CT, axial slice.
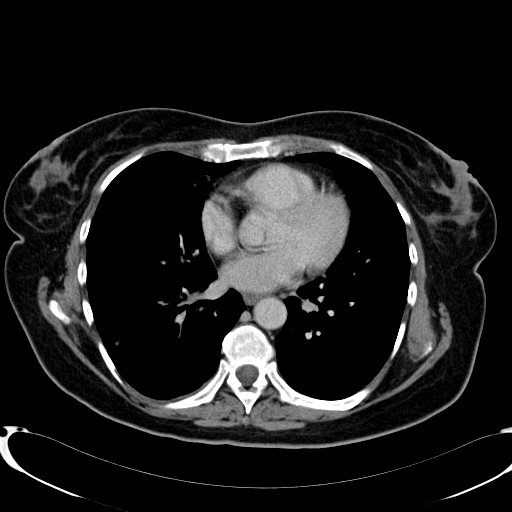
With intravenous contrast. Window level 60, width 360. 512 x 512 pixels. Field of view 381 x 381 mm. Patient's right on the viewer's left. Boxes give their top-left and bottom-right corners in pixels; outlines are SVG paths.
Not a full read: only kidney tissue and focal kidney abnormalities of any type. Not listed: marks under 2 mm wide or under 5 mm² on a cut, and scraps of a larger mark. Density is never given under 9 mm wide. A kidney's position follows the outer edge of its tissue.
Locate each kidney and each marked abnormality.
The slice lies above the level of the kidneys, by about 10 cm; no kidney tissue is cut.